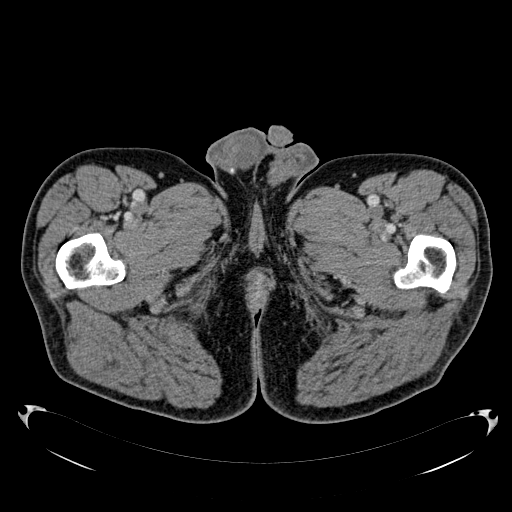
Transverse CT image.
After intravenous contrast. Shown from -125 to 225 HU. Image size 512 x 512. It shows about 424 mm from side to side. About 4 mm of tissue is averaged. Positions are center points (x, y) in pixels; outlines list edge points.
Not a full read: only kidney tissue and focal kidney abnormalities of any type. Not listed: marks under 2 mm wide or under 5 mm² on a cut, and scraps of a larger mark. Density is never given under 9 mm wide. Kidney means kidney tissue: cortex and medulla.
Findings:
No kidney is on this slice, which lies about 26 cm below the level of the kidney.